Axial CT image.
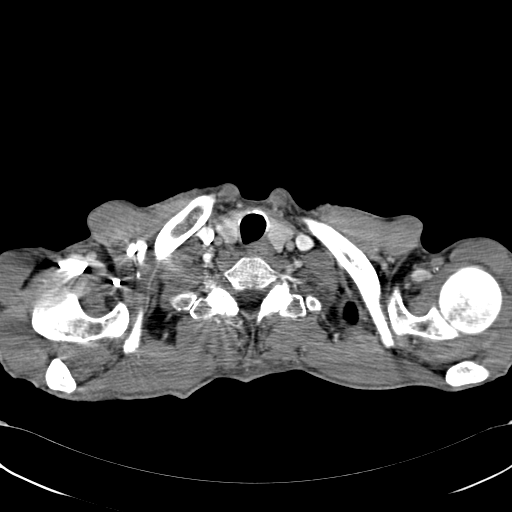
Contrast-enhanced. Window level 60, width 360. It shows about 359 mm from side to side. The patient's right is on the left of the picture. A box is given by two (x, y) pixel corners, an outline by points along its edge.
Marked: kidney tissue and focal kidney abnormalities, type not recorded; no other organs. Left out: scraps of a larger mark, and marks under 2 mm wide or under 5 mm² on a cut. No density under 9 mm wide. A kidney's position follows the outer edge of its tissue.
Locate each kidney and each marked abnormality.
The slice lies above the level of the kidney, by roughly 31 cm; no kidney tissue is cut.